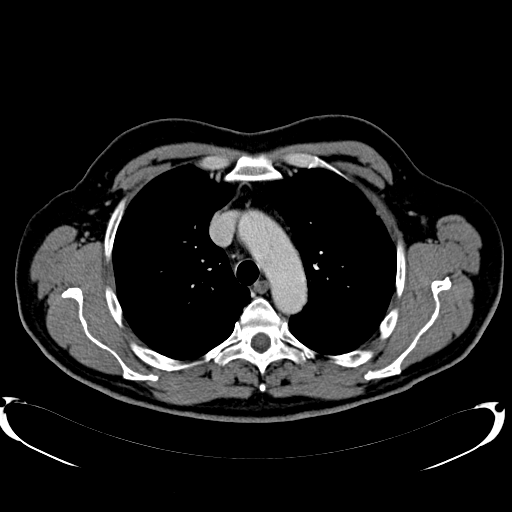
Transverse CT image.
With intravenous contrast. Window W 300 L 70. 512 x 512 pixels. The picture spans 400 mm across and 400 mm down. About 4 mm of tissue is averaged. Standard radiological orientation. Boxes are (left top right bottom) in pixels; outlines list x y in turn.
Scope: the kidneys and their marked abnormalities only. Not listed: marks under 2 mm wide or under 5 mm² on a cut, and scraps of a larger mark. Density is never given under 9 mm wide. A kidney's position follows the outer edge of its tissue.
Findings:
The slice lies above the level of the kidneys, by about 17 cm; no kidney tissue is cut.